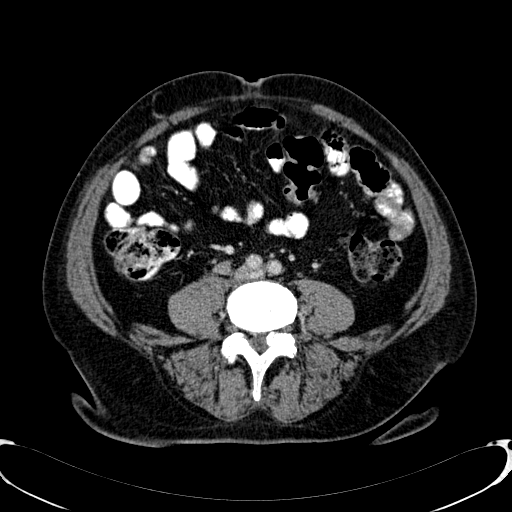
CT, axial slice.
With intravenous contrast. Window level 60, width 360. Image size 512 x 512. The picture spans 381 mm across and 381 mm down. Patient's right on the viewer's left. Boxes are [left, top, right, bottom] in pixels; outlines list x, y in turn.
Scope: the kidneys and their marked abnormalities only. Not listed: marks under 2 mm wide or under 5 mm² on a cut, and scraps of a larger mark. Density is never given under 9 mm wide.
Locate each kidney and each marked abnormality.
The slice lies below the level of the kidneys, by roughly 3 cm; no kidney tissue is cut.